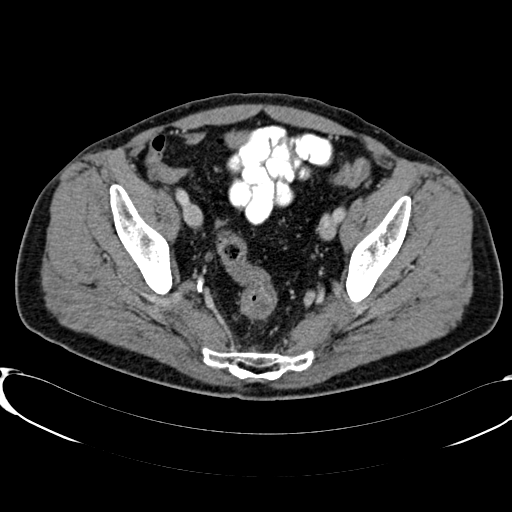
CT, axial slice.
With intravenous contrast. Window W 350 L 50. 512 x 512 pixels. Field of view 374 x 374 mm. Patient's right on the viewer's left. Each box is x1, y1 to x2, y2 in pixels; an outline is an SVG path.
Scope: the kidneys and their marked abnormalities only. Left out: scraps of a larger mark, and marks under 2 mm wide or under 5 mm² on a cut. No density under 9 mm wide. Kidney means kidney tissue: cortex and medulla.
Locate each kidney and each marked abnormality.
The slice lies below the level of the kidneys, by roughly 14 cm; no kidney tissue is cut.